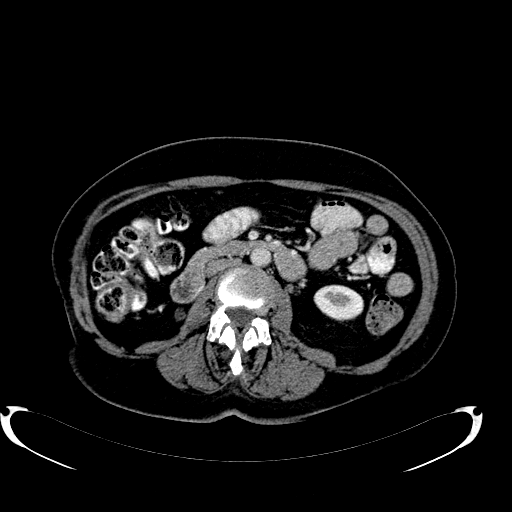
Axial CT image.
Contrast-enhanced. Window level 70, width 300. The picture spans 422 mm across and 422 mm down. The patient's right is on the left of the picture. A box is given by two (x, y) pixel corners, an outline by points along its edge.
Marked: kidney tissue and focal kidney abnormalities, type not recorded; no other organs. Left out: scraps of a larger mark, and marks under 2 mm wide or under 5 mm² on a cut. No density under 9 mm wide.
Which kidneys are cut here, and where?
The right kidney is not seen on this cut. The left renal parenchyma is at (312, 283)-(366, 322), at the level of its lower pole.
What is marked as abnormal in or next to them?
No focal lesion is recorded in the left kidney on this cut.